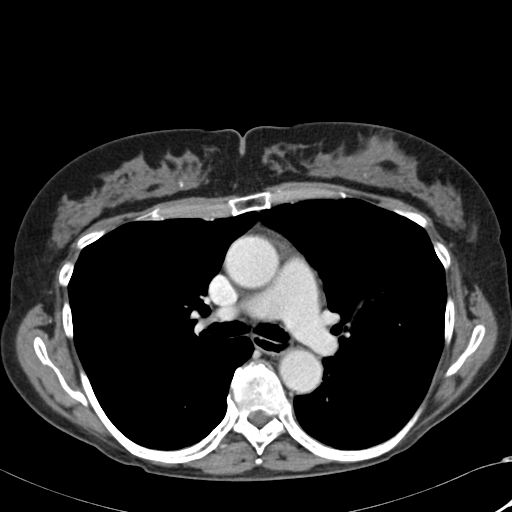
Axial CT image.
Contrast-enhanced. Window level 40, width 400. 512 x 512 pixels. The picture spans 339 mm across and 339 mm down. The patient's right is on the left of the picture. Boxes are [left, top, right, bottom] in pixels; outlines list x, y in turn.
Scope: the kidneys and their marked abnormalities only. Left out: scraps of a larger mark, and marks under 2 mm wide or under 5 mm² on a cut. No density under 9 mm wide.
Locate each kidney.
The slice lies above the level of the kidney, by about 15 cm; no kidney tissue is cut.
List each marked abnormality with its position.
None.